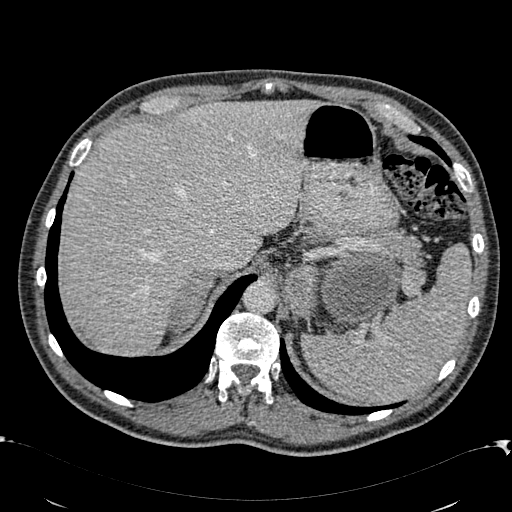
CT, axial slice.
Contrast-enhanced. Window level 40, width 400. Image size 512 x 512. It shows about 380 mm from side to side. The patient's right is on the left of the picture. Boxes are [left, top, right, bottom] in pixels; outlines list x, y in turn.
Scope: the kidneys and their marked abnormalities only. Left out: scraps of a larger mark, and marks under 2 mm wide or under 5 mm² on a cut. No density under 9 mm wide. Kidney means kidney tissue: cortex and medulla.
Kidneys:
The right kidney is not seen on this cut. On the left, this cut meets only the lesion; it joins the kidney tissue on other slices.
The left kidney has a lesion of 57 mm, outline [355, 255, 373, 255, 382, 258, 393, 269, 396, 277, 396, 284, 392, 297, 388, 304, 370, 320, 365, 322, 344, 322, 338, 320, 332, 314, 331, 311, 324, 305, 322, 299, 322, 284, 325, 275, 329, 269, 332, 268, 337, 262]; mean about 20 HU.